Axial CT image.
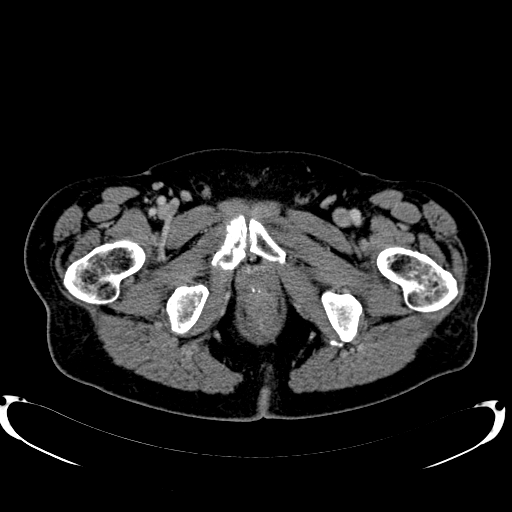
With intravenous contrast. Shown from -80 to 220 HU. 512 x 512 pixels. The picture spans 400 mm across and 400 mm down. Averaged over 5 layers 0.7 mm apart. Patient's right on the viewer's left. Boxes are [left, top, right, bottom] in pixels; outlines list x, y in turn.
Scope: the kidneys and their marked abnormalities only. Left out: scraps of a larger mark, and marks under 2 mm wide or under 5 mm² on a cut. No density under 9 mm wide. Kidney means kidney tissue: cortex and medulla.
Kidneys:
This slice is about 20 cm below the level of the kidneys and shows no kidney.